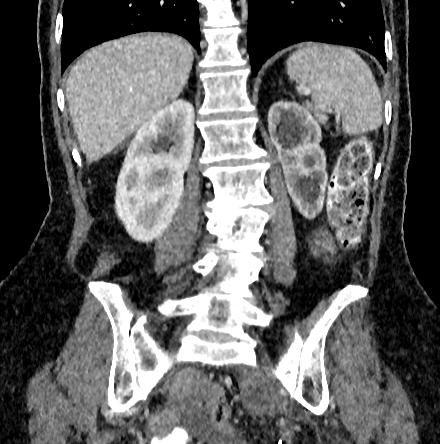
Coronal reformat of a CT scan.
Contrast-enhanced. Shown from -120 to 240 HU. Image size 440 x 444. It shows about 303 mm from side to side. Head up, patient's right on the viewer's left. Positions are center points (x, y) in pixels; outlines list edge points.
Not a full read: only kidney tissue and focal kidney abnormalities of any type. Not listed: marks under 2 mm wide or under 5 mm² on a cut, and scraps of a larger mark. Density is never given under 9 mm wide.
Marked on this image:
Right kidney tissue: outline (177, 100) (185, 100) (192, 105) (194, 117) (193, 150) (190, 159) (191, 163) (184, 174) (183, 192) (179, 198) (176, 213) (172, 220) (164, 227) (161, 232) (158, 233) (151, 240) (138, 240) (128, 233) (118, 214) (118, 207) (116, 201) (118, 176) (128, 155) (133, 140) (143, 125) (159, 109). Left kidney tissue: outline (281, 101) (291, 101) (302, 105) (320, 126) (320, 145) (326, 157) (327, 185) (323, 207) (318, 214) (312, 219) (305, 217) (302, 214) (296, 202) (292, 198) (288, 189) (288, 184) (284, 174) (284, 168) (282, 166) (282, 162) (278, 151) (271, 141) (268, 127) (268, 113) (272, 105).
No focal lesion is recorded in either kidney on this cut.